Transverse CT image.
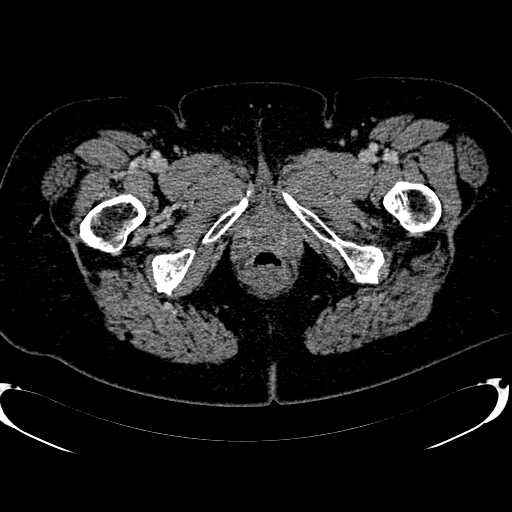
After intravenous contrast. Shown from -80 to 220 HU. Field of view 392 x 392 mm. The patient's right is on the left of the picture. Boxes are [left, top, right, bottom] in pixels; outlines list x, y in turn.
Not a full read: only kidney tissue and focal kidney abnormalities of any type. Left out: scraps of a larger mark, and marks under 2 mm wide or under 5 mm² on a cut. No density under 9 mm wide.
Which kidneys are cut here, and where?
This slice is about 20 cm below the level of the kidneys and shows no kidney.
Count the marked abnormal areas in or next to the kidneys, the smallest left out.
None.